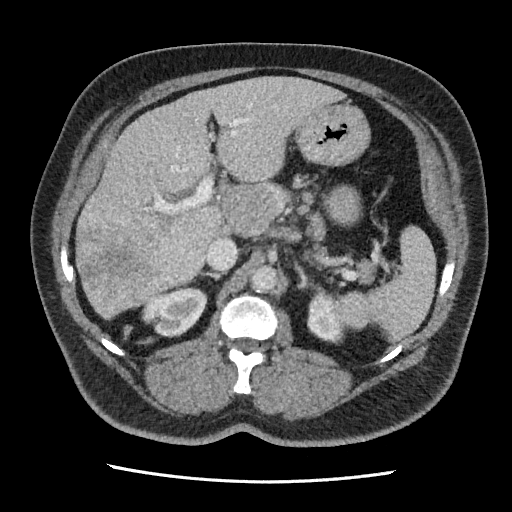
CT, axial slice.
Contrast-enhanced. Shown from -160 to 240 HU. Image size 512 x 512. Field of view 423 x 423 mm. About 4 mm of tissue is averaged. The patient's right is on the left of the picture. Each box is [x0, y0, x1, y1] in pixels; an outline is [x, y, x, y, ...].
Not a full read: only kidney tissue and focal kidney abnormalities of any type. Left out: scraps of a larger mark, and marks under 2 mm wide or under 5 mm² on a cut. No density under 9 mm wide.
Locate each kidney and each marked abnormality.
Right kidney tissue: [143, 287, 208, 338]; the slice crosses its upper third. Left kidney tissue: [306, 292, 345, 343]; the slice crosses its upper third.
No focal abnormality is marked in either kidney on this image.